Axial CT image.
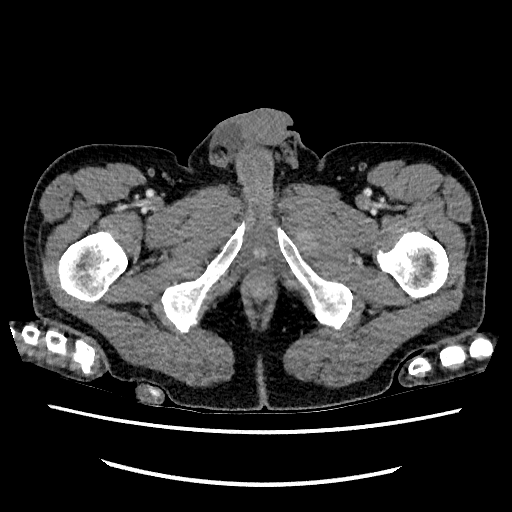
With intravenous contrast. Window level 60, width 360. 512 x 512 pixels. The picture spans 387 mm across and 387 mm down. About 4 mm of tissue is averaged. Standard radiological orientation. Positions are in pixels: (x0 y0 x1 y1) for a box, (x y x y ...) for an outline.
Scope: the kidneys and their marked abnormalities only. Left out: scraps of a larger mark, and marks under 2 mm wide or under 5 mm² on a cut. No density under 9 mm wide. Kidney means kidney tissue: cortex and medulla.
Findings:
The slice lies below the level of the kidney, by about 23 cm; no kidney tissue is cut.